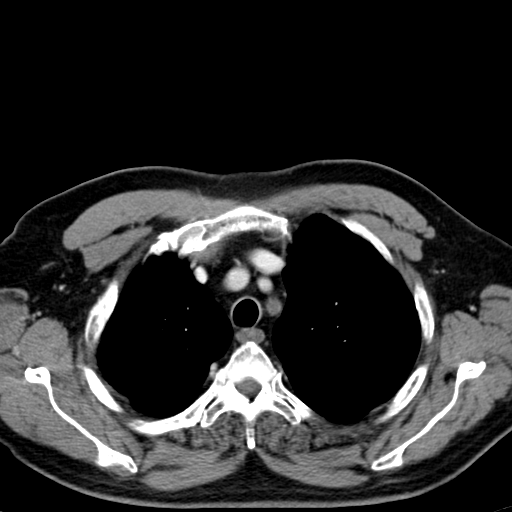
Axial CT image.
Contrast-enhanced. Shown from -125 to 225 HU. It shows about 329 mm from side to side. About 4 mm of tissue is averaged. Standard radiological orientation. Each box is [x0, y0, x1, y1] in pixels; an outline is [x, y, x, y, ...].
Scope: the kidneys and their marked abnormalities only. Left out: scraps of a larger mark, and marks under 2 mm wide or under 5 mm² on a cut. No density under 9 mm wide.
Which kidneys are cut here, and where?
The slice lies above the level of the kidneys, by roughly 18 cm; no kidney tissue is cut.
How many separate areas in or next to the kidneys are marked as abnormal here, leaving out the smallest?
None.